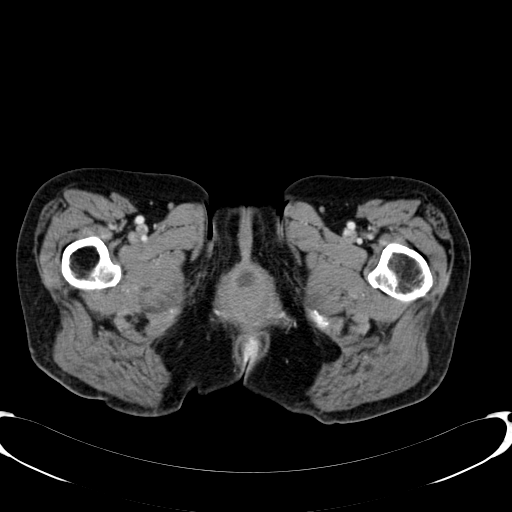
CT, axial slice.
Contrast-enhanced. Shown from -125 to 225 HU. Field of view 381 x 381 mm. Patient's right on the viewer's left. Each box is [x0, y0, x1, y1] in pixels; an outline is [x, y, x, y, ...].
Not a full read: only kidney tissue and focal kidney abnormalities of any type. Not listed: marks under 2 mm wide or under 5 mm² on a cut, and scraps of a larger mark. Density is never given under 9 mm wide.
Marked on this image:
This slice is about 20 cm below the level of the kidney and shows no kidney.